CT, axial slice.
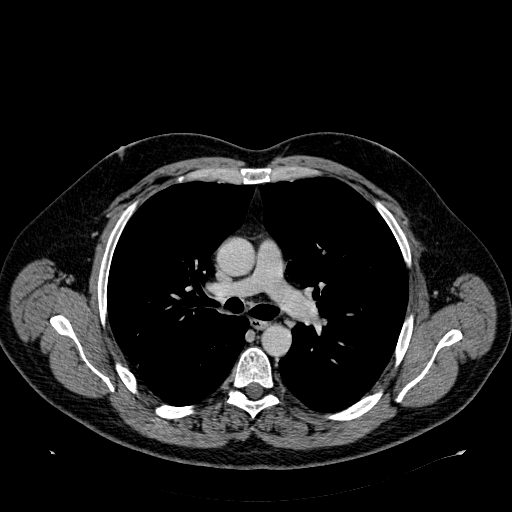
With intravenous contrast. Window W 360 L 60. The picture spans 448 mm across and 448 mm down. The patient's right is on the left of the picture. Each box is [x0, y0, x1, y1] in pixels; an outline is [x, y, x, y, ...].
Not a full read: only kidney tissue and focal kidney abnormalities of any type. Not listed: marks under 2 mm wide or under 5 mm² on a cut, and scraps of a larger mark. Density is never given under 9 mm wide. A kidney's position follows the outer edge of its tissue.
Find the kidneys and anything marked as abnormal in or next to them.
This slice is roughly 17 cm above the level of the kidneys and shows no kidney.